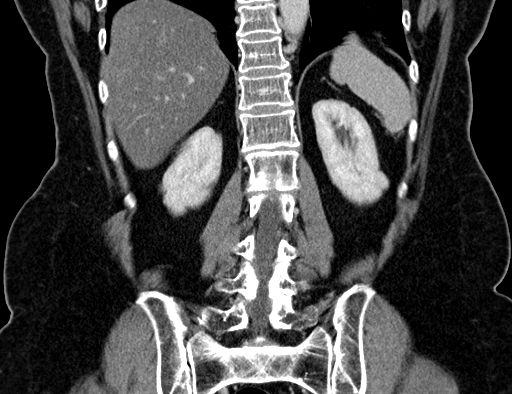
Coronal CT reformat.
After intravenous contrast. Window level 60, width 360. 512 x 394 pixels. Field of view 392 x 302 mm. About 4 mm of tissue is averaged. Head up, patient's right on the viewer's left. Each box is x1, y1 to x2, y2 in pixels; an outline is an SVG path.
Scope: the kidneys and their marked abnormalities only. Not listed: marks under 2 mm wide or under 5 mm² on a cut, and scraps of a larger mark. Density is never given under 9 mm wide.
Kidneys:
The right renal parenchyma is at x1=160 y1=124 x2=224 y2=216. The left renal parenchyma is at x1=310 y1=97 x2=390 y2=204.
No focal lesion is recorded in either kidney on this cut.